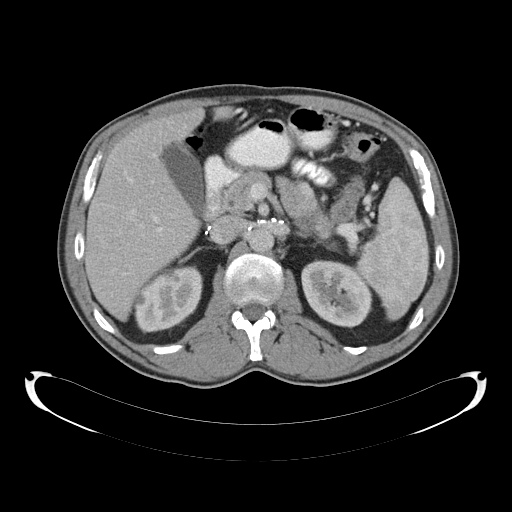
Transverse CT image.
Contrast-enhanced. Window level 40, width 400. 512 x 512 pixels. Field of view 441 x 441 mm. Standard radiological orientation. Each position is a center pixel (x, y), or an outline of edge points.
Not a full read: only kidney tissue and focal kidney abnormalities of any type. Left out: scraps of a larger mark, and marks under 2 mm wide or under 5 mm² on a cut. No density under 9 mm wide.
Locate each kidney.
Right kidney tissue: outline (185, 267) (196, 268) (200, 272) (202, 277) (201, 297) (195, 310) (192, 313) (190, 313) (185, 319) (183, 319) (180, 323) (169, 327) (168, 329) (159, 329) (153, 331) (143, 331) (140, 329) (136, 320) (136, 306) (141, 305) (145, 302) (145, 298) (142, 290) (158, 275) (164, 277) (172, 276) (178, 282) (180, 279) (180, 278) (174, 272) (174, 269), cut through its upper third. Left kidney tissue: outline (315, 261) (339, 262) (340, 264) (353, 268) (365, 281) (369, 288) (370, 294) (372, 295) (372, 303) (370, 304) (370, 310) (367, 317) (361, 324) (352, 327) (333, 324) (327, 322) (325, 319) (320, 317) (311, 308) (304, 294) (302, 284) (302, 271) (304, 267) (306, 267) (311, 262); the slice crosses its upper third.
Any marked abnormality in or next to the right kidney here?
Yes. 11 by 9 mm lesion of the right kidney, lateral part, at center (140, 299); about 40 HU inside, hypodense to the adjacent parenchyma (120 HU). 17 by 8 mm lesion of the right kidney, anterior part, at center (170, 276).
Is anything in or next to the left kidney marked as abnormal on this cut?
None to list on this cut.